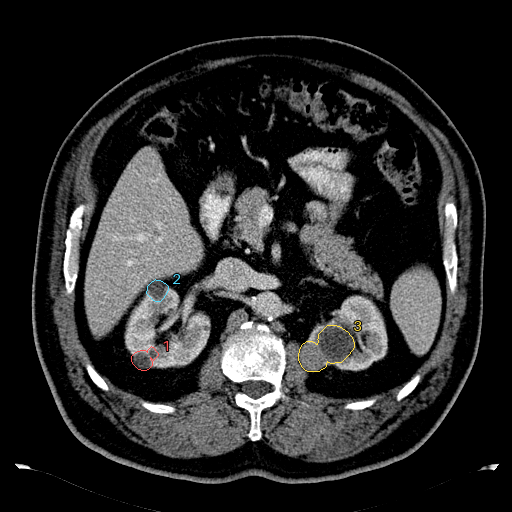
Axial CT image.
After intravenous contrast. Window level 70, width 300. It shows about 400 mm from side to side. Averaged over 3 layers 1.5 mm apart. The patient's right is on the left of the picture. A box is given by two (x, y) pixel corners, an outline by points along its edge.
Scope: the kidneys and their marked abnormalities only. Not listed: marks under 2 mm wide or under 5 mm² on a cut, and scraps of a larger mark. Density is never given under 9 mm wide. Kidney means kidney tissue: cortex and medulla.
Right kidney tissue: outline (168, 288) (173, 289) (177, 293) (179, 302) (177, 310) (173, 314) (165, 314) (157, 318) (155, 324) (154, 338) (154, 342) (157, 345) (165, 344) (166, 346) (170, 340) (173, 340) (175, 338) (179, 339) (186, 331) (189, 319) (197, 312) (201, 312) (202, 314) (206, 315) (210, 321) (210, 326) (206, 325) (204, 327) (205, 330) (210, 330) (210, 337) (207, 340) (206, 346) (195, 360) (190, 362) (188, 365) (182, 367) (151, 366) (149, 357) (151, 356) (153, 359) (157, 355) (153, 349) (152, 348) (149, 351) (149, 354) (145, 352) (141, 352) (133, 356) (127, 347) (127, 343) (125, 342) (125, 333) (127, 332) (129, 317) (131, 316) (134, 308) (141, 304) (141, 301) (145, 297) (146, 293) (154, 299) (160, 300). Left kidney tissue: outline (354, 296) (360, 296) (369, 300) (377, 308) (386, 327) (388, 337) (388, 352) (381, 359) (376, 361) (366, 369) (362, 370) (343, 370) (332, 365) (325, 365) (326, 360) (331, 362) (341, 361) (353, 347) (358, 350) (365, 343) (366, 338) (363, 335) (358, 334) (351, 338) (340, 326) (339, 328) (328, 327) (320, 335) (320, 343) (318, 346) (312, 343) (307, 343) (312, 330) (317, 324) (335, 320) (338, 317) (339, 311) (343, 304) (349, 298), at the level of its upper pole.
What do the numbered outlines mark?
1. The right kidney has a lesion of 19 mm, posterolateral part, average density 15 HU, lower than the kidney tissue beside it (about 110 HU).
2. 16 mm lesion of the right kidney, anterior part, average density 20 HU, near water density.
3. 44 mm lesion of the left kidney, medial part, average density 30 HU, hypodense to the adjacent parenchyma (65 HU).
Marked but not outlined on the picture:
Lesion of the right kidney, medial part, 6 mm, at (203, 324)-(212, 332).